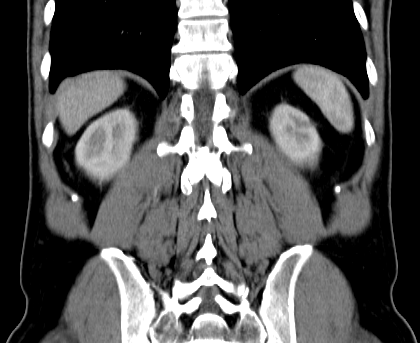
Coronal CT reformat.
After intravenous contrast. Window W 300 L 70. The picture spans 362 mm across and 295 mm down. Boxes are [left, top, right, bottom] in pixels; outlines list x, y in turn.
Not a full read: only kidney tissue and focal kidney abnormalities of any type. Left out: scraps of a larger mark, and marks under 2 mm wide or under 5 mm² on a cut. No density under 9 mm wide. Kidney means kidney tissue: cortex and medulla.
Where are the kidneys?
The right renal parenchyma is at [73, 106, 139, 186]. Left kidney [268, 100, 324, 169].
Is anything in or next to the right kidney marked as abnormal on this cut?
No. No abnormality is recorded in the right kidney on this cut.
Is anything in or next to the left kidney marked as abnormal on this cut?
None to list on this cut.